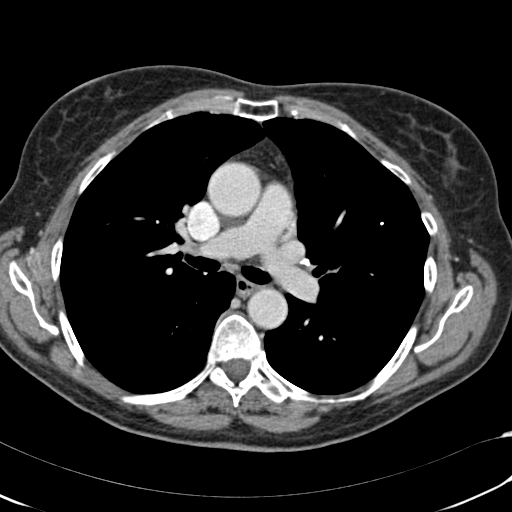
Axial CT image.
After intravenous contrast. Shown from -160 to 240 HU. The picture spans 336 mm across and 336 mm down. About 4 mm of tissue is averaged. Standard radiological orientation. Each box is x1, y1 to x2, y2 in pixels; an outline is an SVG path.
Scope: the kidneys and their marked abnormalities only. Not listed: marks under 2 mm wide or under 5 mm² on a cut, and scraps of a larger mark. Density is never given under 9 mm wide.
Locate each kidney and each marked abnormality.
The slice lies above the level of the kidneys, by roughly 15 cm; no kidney tissue is cut.